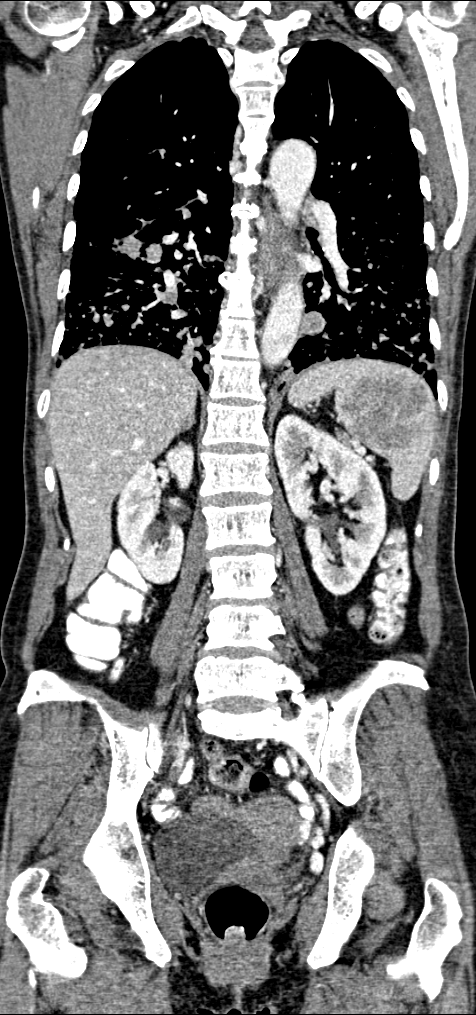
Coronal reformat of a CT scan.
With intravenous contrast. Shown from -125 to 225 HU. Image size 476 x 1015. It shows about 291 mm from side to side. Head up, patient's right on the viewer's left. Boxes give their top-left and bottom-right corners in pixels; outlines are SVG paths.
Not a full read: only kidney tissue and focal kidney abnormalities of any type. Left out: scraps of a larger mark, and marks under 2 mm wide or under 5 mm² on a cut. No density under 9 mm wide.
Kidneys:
Right kidney tissue: in two parts, outline M145 464H152L156 468V486L154 488L152 499L157 504V510L152 522L144 531L143 535L145 539L151 542L157 551H160L163 549L174 530H179L183 536V553L180 567L177 571L175 579L167 584H155L146 579L119 538V504L122 489L135 472L142 465Z and outline M177 447H186L193 454L190 480L189 483L186 486H182L178 482L175 475L168 468L167 456L169 452Z. Left kidney tissue: outline M290 415L301 417L313 426L329 434L331 437L342 442L344 445L350 447L356 453L363 457L376 474L381 485L384 501L386 503V531L384 533L383 540L379 544L378 549L371 559L370 565L365 574L355 588L346 595L332 594L323 585L314 571L312 567L311 554L306 542L307 524L293 512V510L289 506L288 499L284 490V485L280 475V468L276 460L274 445L276 441V431L279 423L284 417Z.
[{"finding": "focal lesion", "kidney": "right", "size": "16 mm", "density": "attenuation near 25 HU, hypodense to the adjacent parenchyma (185 HU)", "location": "x1=142 y1=519 x2=170 y2=543"},
{"finding": "focal lesion", "kidney": "left", "notes": "seen only at its margin on this cut", "location": "x1=286 y1=444 x2=295 y2=448"}]